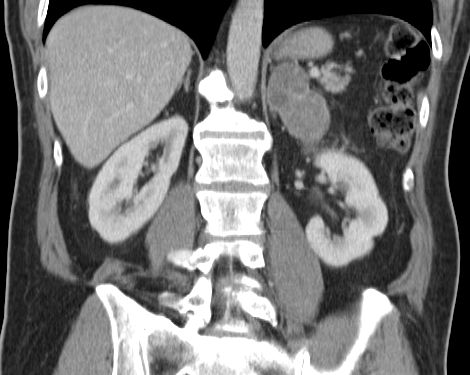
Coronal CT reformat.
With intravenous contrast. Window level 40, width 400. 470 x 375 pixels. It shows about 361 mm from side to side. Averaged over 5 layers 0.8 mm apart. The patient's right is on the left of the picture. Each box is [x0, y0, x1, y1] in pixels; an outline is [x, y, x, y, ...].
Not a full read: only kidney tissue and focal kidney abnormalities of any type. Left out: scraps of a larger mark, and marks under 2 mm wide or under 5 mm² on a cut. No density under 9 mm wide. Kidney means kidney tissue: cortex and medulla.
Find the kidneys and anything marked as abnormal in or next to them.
Right kidney tissue: [87, 114, 190, 245]. Left kidney [304, 149, 389, 269].
No lesion is recorded in either kidney on this cut.